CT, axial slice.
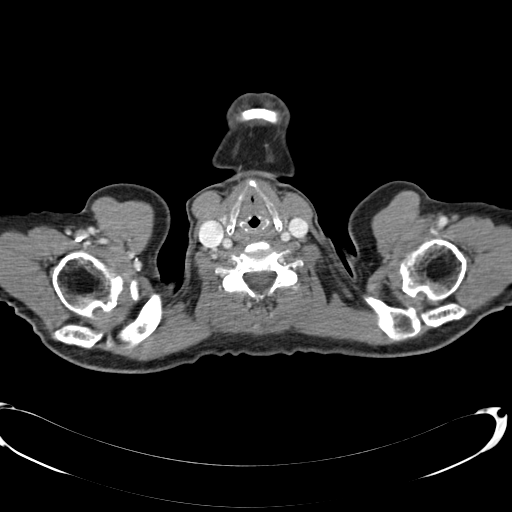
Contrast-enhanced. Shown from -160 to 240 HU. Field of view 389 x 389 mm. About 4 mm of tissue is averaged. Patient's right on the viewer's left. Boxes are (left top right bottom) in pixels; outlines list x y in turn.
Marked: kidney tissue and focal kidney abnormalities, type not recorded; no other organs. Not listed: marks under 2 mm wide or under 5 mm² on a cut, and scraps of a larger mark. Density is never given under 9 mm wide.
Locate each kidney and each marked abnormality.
The slice lies above the level of the kidney, by roughly 30 cm; no kidney tissue is cut.